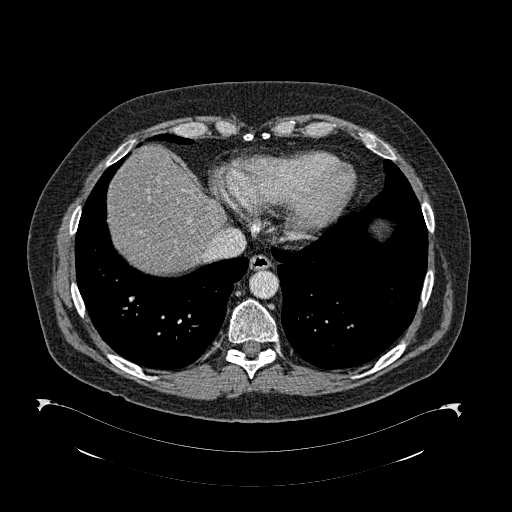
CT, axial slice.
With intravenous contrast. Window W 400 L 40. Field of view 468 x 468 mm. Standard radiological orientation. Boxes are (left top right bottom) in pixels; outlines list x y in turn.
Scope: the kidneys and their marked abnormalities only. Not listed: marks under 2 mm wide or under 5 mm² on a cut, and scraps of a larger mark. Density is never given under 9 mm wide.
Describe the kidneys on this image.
No kidney is on this slice, which lies roughly 7 cm above the level of the kidneys.